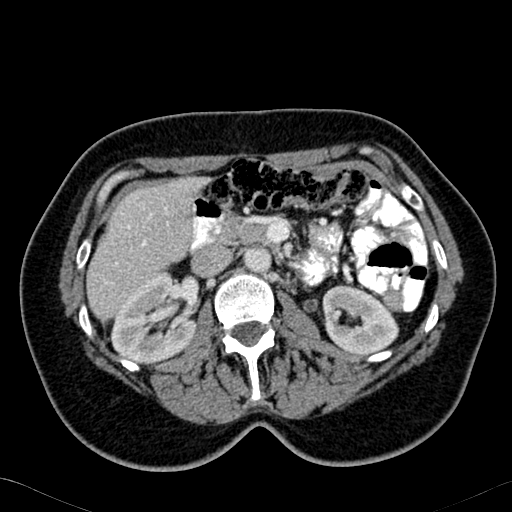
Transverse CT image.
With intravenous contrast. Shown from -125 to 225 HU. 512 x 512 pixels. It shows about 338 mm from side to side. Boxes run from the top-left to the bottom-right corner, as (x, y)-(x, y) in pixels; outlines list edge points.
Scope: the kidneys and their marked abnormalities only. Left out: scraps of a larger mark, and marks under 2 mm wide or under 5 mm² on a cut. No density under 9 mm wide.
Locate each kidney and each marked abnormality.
Right kidney tissue: (109, 272)-(199, 366). Left kidney tissue: (321, 284)-(401, 357).
No focal lesion is recorded in either kidney on this cut.